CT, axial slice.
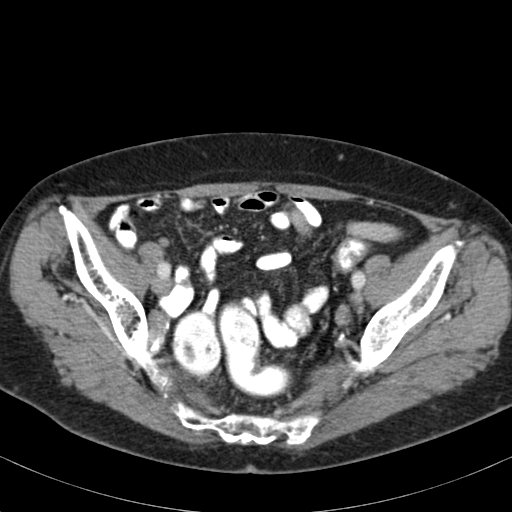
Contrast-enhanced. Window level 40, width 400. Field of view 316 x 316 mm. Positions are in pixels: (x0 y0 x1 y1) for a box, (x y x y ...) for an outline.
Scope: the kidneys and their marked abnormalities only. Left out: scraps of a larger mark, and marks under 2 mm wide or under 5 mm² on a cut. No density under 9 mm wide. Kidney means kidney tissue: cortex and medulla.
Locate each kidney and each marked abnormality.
No kidney is on this slice, which lies about 12 cm below the level of the kidneys.